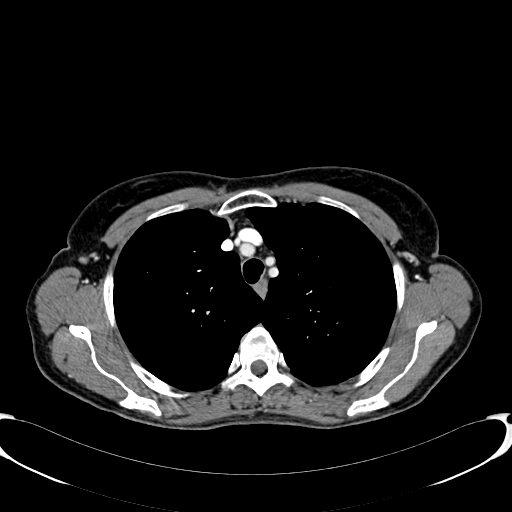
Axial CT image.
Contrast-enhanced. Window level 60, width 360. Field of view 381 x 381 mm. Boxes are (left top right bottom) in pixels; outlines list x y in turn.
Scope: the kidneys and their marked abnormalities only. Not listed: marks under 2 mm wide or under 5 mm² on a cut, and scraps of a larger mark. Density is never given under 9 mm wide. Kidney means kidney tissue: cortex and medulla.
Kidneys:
This slice is about 22 cm above the level of the kidneys and shows no kidney.